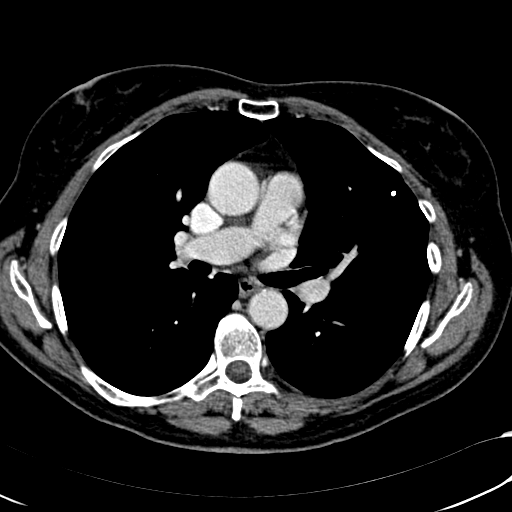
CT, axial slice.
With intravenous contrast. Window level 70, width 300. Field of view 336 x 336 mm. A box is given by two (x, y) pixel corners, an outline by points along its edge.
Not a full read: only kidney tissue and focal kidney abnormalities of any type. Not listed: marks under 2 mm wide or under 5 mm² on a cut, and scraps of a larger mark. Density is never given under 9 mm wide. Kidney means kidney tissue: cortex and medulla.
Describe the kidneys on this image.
This slice is roughly 14 cm above the level of the kidneys and shows no kidney.